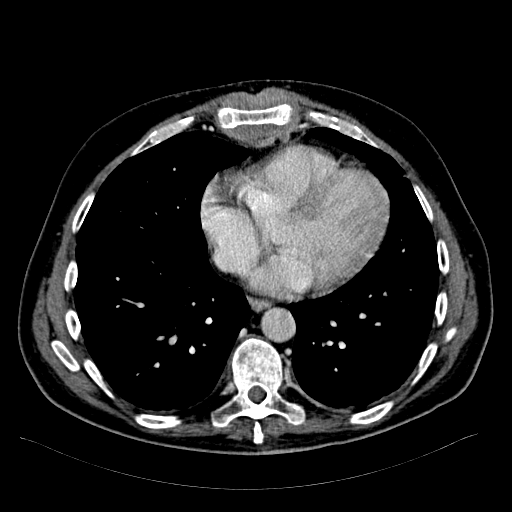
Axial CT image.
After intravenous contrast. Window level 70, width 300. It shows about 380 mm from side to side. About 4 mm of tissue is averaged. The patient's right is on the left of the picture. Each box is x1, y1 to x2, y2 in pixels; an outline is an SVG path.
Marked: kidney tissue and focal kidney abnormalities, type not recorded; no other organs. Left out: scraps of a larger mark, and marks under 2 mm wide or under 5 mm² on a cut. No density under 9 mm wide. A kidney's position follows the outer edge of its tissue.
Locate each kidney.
No kidney is on this slice, which lies roughly 9 cm above the level of the kidneys.
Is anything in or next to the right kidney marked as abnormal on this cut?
No.
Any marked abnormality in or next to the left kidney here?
No.